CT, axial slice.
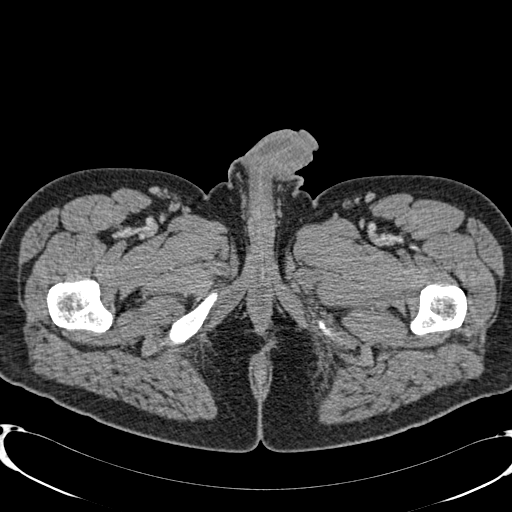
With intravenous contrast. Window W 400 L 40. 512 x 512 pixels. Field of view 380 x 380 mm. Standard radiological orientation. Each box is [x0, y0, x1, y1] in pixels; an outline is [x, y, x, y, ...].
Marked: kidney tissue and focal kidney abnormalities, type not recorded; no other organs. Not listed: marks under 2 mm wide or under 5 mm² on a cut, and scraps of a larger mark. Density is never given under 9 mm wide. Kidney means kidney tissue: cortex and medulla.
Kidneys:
The slice lies below the level of the kidneys, by roughly 29 cm; no kidney tissue is cut.